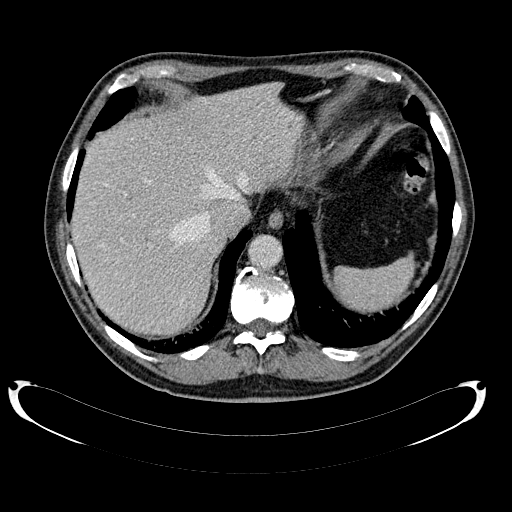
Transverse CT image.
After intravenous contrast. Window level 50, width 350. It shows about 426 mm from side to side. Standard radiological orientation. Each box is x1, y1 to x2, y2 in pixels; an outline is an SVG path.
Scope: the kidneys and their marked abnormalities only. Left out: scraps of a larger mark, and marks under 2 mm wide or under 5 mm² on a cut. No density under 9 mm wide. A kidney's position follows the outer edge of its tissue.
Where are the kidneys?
This slice is about 3 cm above the level of the kidneys and shows no kidney.
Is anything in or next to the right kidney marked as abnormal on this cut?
No.
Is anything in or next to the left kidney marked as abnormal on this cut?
No.